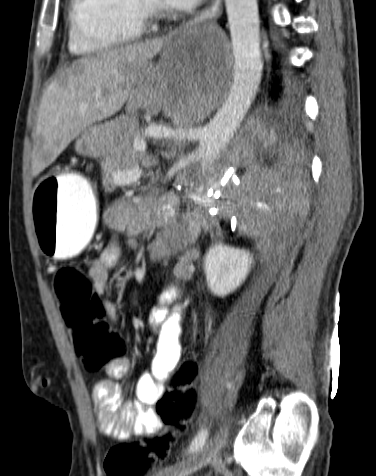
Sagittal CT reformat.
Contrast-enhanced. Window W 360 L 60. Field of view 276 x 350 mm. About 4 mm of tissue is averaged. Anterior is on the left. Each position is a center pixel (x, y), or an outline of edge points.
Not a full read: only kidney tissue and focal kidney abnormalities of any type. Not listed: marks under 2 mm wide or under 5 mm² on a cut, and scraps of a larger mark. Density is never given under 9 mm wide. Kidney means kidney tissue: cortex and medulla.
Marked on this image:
Left kidney tissue: outline (214, 244) (225, 244) (236, 249) (242, 250) (250, 256) (253, 263) (248, 269) (246, 277) (239, 283) (237, 288) (226, 295) (218, 295) (212, 291) (209, 281) (206, 277) (207, 273) (204, 262) (207, 258) (206, 255) (209, 249).
No focal abnormality is marked in the left kidney on this image.